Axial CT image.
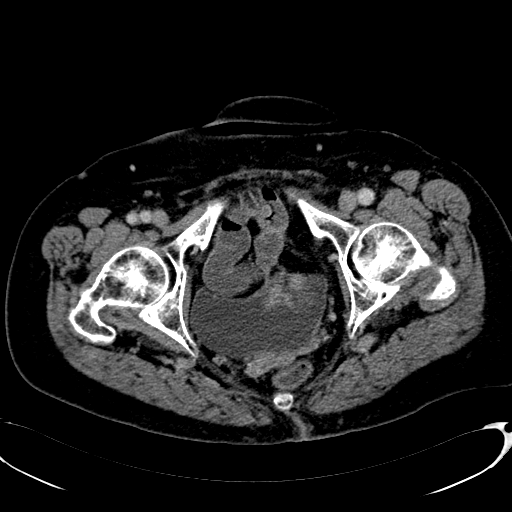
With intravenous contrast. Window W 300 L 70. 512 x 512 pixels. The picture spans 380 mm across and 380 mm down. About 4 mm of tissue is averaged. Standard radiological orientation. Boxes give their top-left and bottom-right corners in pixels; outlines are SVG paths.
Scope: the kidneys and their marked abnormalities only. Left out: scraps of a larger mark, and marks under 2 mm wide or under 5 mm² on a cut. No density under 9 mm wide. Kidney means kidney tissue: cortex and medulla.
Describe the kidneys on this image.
The slice lies below the level of the kidneys, by about 13 cm; no kidney tissue is cut.